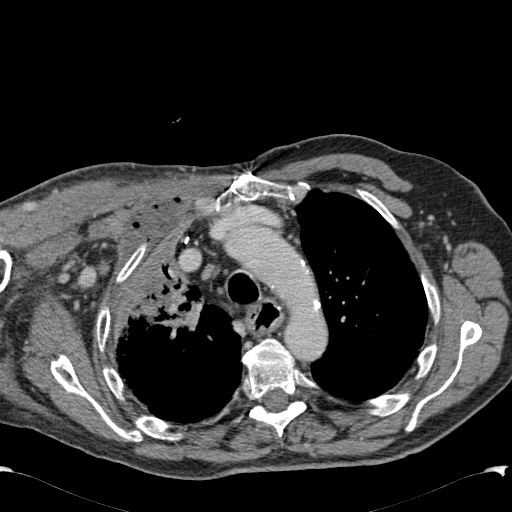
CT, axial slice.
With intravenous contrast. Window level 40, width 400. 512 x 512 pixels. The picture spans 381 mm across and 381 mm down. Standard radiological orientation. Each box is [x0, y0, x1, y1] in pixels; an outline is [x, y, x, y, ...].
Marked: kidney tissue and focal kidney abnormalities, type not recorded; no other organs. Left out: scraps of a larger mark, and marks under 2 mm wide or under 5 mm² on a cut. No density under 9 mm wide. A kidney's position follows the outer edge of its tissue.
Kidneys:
No kidney is on this slice, which lies about 19 cm above the level of the kidneys.